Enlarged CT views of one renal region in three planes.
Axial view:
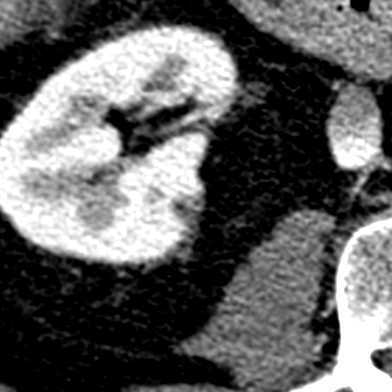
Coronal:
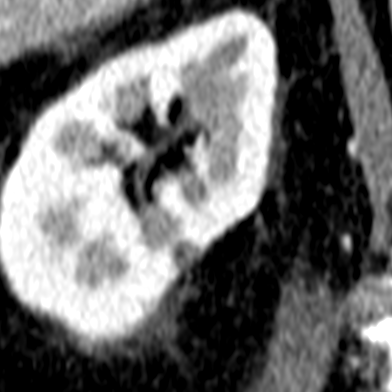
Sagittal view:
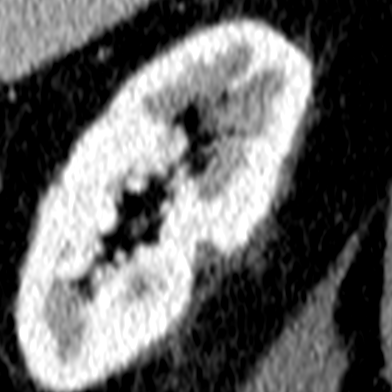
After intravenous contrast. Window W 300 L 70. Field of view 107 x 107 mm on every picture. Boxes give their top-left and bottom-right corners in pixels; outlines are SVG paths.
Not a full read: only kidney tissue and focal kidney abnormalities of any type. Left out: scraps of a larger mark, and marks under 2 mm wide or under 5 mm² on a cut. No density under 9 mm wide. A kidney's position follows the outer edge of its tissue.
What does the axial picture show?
Right kidney tissue: x1=0 y1=24 x2=241 y2=268, cut through its interpolar region.
- Focal abnormality of the right kidney, posteromedial part, 0.8 x 0.6 cm, at x1=169 y1=194 x2=203 y2=221.
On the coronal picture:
Right kidney tissue: outline M229 9L251 10L269 28L274 38L276 65L280 72V89L276 96L270 162L265 173L259 199L251 212L240 223L226 234L218 236L212 245L202 249L189 241L176 243L171 254L176 269L175 281L137 333L123 341H111L102 345L85 341L80 336L73 334L65 325L59 323L52 315L44 313L37 307L23 301L12 288L0 259V195L2 188L9 178L13 166L19 160L24 143L38 117L105 60L115 58L132 48L152 47L190 26L199 25L209 15L222 14Z.
- Focal abnormality of the right kidney, medial part, 0.8 x 0.8 cm, at x1=169 y1=239 x2=202 y2=270.
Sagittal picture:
The right renal parenchyma is at x1=12 y1=16 x2=315 y2=391.
- 0.9 x 0.7 cm focal abnormality of the right kidney, posterior interpolar region, at x1=193 y1=239 x2=225 y2=270.
The focal abnormality at x1=169 y1=194 x2=203 y2=221 (axial), x1=169 y1=239 x2=202 y2=270 (coronal) and x1=193 y1=239 x2=225 y2=270 (sagittal) is one and the same: right kidney, posteromedial interpolar region, transverse 8 mm, AP 8 mm, craniocaudal 7 mm.